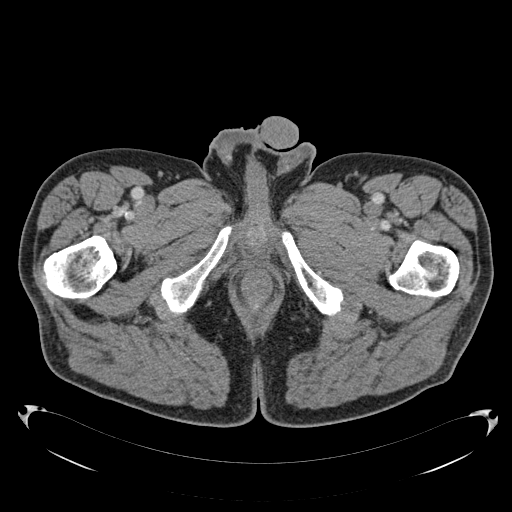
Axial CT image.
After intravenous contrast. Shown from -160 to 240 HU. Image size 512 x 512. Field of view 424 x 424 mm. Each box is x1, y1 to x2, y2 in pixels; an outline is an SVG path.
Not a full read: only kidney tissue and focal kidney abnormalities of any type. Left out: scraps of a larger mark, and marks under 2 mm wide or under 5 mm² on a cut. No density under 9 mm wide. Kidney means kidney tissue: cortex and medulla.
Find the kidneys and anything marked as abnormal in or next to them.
This slice is roughly 24 cm below the level of the kidney and shows no kidney.